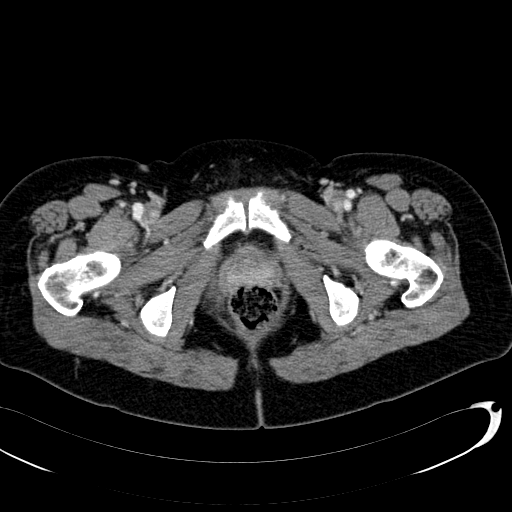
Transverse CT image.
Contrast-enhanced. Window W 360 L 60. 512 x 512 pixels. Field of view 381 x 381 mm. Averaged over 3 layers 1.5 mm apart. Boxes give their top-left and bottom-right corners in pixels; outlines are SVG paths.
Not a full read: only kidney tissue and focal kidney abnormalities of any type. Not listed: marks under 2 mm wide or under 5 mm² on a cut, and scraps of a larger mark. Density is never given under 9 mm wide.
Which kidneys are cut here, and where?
The slice lies below the level of the kidneys, by roughly 17 cm; no kidney tissue is cut.
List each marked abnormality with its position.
None.